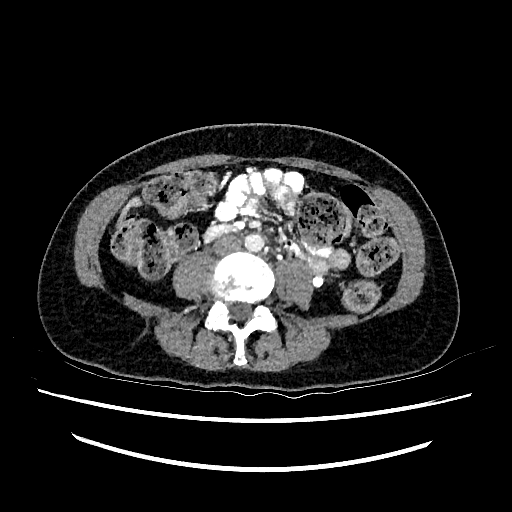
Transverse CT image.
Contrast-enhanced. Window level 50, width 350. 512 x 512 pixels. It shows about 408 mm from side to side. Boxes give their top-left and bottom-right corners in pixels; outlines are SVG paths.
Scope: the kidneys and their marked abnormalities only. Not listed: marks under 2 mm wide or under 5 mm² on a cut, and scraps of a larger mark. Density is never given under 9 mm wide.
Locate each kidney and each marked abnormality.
No kidney is on this slice, which lies less than 3 cm below the level of the kidneys.